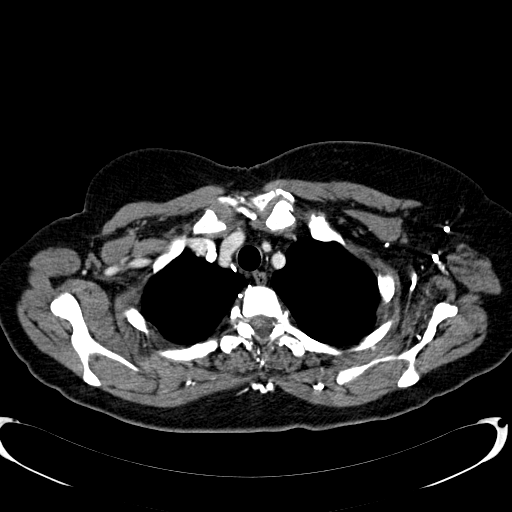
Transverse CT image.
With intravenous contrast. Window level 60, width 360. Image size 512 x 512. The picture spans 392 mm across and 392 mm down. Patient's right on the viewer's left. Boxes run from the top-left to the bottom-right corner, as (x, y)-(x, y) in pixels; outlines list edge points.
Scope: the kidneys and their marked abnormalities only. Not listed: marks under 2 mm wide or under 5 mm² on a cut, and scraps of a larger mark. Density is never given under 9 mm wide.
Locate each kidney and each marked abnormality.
This slice is about 25 cm above the level of the kidneys and shows no kidney.